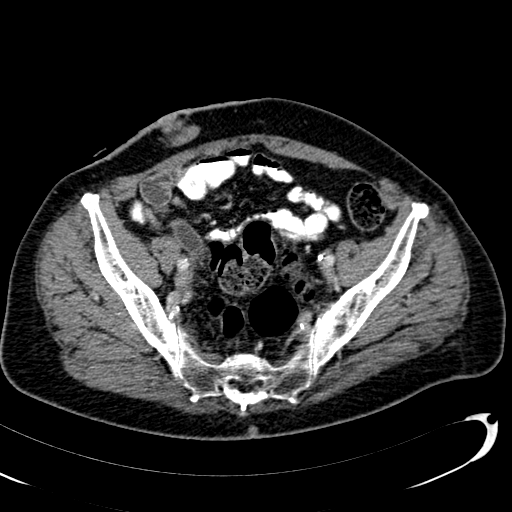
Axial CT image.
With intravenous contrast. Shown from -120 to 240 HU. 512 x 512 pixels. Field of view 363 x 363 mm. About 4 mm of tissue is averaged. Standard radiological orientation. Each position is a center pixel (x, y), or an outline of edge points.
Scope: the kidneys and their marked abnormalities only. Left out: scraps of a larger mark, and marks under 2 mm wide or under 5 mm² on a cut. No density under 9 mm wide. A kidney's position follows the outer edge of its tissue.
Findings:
No kidney is on this slice, which lies roughly 7 cm below the level of the kidneys.